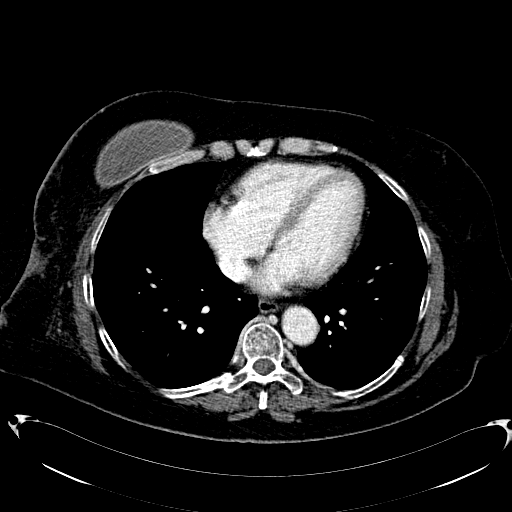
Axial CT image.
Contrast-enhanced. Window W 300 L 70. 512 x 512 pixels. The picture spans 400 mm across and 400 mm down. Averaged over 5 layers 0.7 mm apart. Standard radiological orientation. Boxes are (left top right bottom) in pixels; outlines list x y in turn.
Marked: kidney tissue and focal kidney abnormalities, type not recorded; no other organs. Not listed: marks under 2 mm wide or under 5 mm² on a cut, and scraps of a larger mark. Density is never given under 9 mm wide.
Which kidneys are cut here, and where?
The slice lies above the level of the kidneys, by about 9 cm; no kidney tissue is cut.
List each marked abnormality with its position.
None.